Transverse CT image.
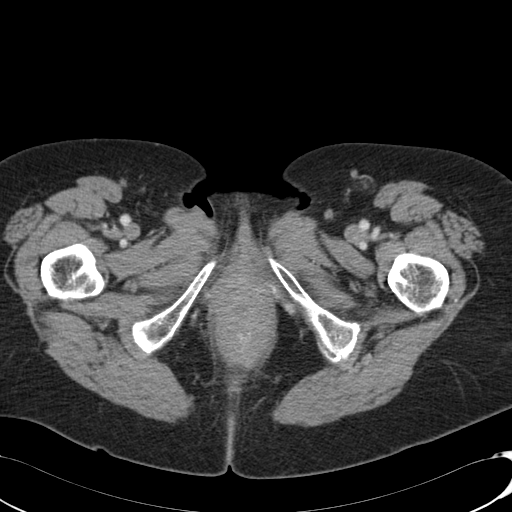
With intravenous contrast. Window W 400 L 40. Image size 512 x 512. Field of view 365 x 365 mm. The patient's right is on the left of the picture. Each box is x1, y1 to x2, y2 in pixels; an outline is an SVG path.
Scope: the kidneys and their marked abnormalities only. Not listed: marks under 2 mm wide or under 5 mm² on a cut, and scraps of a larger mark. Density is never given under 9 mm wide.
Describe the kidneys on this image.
The slice lies below the level of the kidneys, by about 19 cm; no kidney tissue is cut.